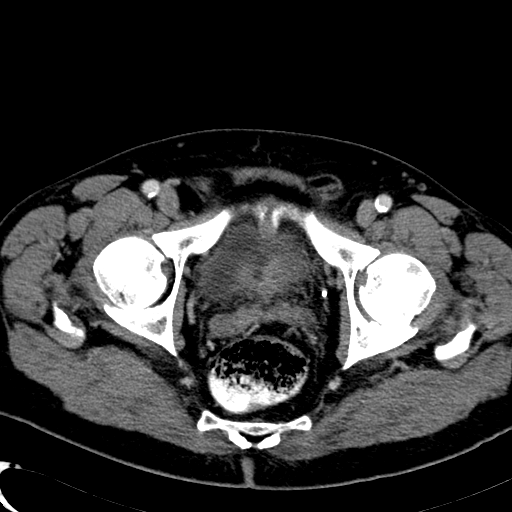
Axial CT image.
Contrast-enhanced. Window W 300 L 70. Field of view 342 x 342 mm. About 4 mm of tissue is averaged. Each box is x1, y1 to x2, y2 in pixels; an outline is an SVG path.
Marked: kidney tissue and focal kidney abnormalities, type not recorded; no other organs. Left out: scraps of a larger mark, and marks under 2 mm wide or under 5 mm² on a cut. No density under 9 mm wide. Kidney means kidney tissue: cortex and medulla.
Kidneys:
The slice lies below the level of the kidneys, by about 15 cm; no kidney tissue is cut.